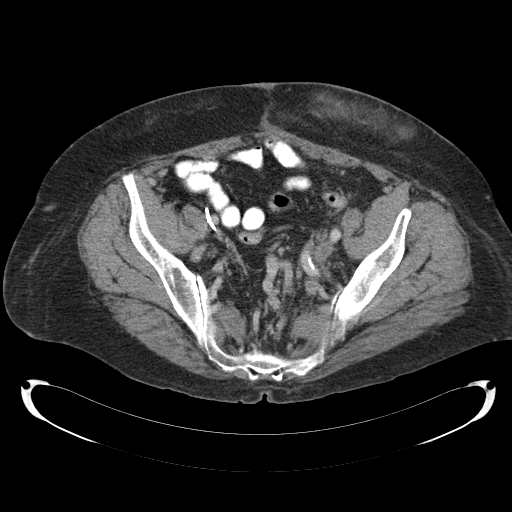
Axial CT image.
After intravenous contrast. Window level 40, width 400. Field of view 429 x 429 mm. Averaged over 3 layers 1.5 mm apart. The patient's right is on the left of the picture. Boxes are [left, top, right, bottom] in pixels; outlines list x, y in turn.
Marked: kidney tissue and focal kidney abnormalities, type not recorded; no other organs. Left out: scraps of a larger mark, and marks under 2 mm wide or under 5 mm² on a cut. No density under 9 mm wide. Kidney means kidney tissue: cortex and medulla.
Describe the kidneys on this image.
This slice is about 11 cm below the level of the kidney and shows no kidney.